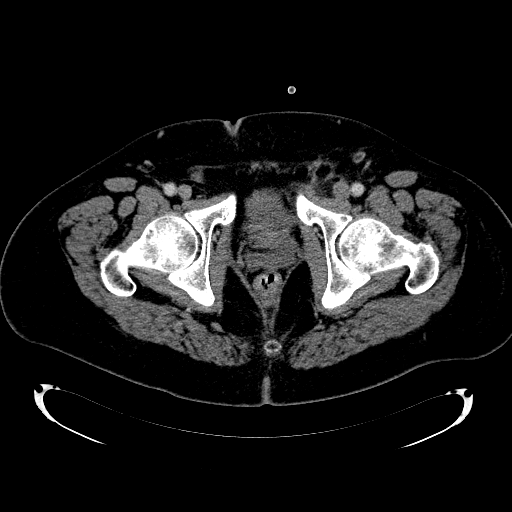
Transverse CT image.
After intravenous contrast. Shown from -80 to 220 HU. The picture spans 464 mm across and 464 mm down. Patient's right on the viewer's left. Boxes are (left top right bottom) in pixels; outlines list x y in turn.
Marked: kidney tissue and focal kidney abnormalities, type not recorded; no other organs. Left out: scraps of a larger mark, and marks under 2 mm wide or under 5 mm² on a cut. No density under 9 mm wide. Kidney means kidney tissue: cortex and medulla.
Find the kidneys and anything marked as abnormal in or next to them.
This slice is roughly 20 cm below the level of the kidneys and shows no kidney.